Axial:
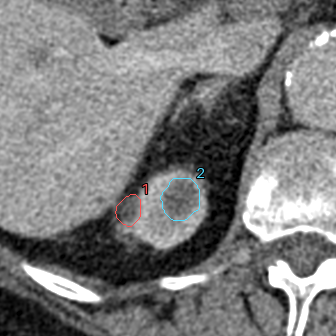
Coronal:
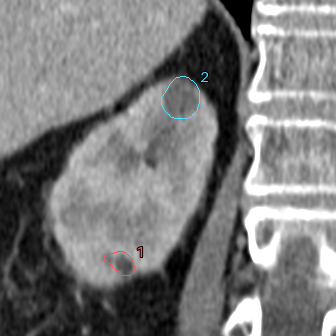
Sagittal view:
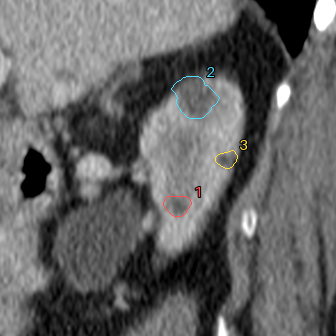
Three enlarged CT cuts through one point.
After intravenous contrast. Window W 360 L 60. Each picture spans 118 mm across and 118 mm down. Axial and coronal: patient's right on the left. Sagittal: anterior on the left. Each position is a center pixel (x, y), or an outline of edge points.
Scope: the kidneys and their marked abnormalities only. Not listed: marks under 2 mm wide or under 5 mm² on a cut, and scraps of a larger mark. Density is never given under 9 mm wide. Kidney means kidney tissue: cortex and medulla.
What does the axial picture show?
Right kidney tissue: outline (177, 168) (196, 171) (200, 173) (205, 180) (205, 213) (200, 225) (193, 230) (186, 239) (182, 239) (175, 244) (173, 248) (167, 251) (155, 248) (153, 244) (147, 244) (139, 239) (130, 237) (125, 230) (119, 230) (118, 226) (121, 222) (131, 225) (138, 218) (139, 200) (137, 196) (141, 192) (143, 185) (151, 180) (155, 173) (172, 171), at the level of its upper pole.
1. Abnormality of the right kidney, lateral part, 1.0 x 0.8 cm.
2. The right kidney has an abnormality of 1.5 x 1.3 cm, attenuation near 25 HU, darker than the nearby kidney tissue (about 100 HU).
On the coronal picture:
Right kidney tissue: outline (169, 75) (176, 75) (177, 79) (163, 98) (163, 104) (172, 116) (190, 116) (196, 110) (199, 90) (210, 101) (214, 111) (216, 133) (213, 157) (199, 205) (179, 241) (173, 247) (163, 266) (159, 270) (124, 286) (87, 288) (73, 273) (70, 264) (60, 250) (50, 226) (48, 211) (50, 208) (49, 203) (53, 196) (54, 186) (74, 149) (87, 134) (102, 122) (111, 121) (133, 100) (138, 98) (151, 84) (158, 82).
1. 1.1 x 0.7 cm abnormality of the right kidney.
2. The right kidney has an abnormality of 1.4 x 1.2 cm, upper pole.
Marked but not outlined on the picture:
Right renal abnormality, at center (47, 192); only its edge is cut here.
Abnormality of the right kidney, at center (68, 213); seen only at its margin on this cut.
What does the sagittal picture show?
Right kidney tissue: outline (201, 74) (223, 74) (237, 85) (242, 101) (242, 134) (236, 151) (218, 157) (218, 162) (228, 168) (228, 181) (225, 189) (208, 213) (203, 227) (189, 243) (175, 247) (165, 240) (162, 233) (159, 208) (150, 192) (146, 162) (139, 158) (139, 139) (143, 135) (143, 127) (150, 114) (163, 104) (172, 92) (176, 92) (179, 96) (178, 103) (188, 116) (201, 117) (209, 110) (210, 106) (216, 102) (218, 98) (203, 85) (202, 80) (199, 78).
1. 0.9 x 0.6 cm abnormality of the right kidney.
2. Abnormality of the right kidney, upper pole, 1.6 x 1.4 cm.
3. 0.7 x 0.5 cm abnormality of the right kidney, posterior part.
The abnormality at center (180, 199) (axial), center (180, 97) (coronal) and center (195, 97) (sagittal) is one and the same: right kidney, upper pole, 13 x 16 x 14 mm (transverse x AP x craniocaudal).